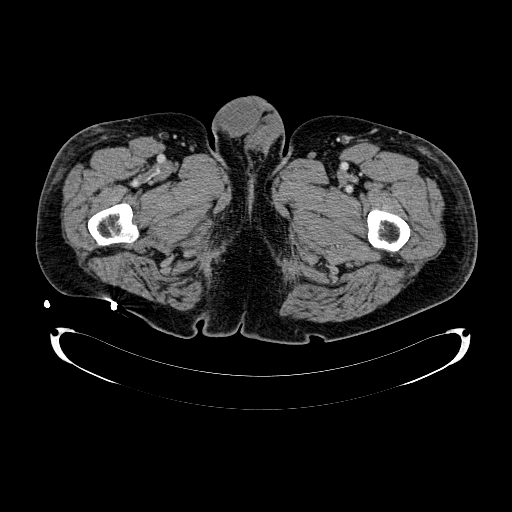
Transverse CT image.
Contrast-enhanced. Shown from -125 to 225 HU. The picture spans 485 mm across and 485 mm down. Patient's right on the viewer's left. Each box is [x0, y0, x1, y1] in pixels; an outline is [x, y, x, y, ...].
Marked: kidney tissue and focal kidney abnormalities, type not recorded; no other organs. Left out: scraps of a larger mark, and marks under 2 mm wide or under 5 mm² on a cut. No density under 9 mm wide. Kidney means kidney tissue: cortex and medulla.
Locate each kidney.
This slice is about 24 cm below the level of the kidneys and shows no kidney.
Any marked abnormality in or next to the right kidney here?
No.
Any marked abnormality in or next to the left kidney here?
No.